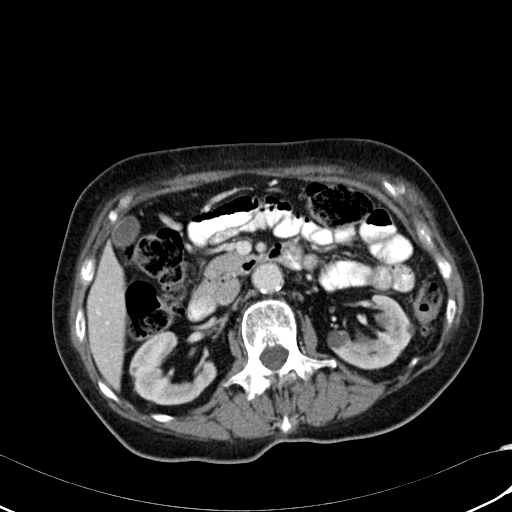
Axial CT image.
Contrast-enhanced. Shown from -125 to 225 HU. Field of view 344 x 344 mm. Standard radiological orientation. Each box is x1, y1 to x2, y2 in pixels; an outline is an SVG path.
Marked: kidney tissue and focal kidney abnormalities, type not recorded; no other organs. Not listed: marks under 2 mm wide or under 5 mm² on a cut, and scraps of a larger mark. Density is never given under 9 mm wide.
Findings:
Right kidney tissue: x1=128 y1=330 x2=218 y2=407. Left kidney tissue: outline M376 295H383L392 299L402 308L409 321L407 331L412 337L410 339V342L390 365L382 368H361L344 361L332 349L343 345L349 340L359 343L370 342L375 337L376 333L383 325L377 310L371 303L372 298Z; the slice crosses its interpolar region.
Right renal lesion, at x1=132 y1=367 x2=137 y2=373; seen only at its margin on this cut. The left kidney has a lesion of 16 by 12 mm, medial part, at x1=325 y1=330 x2=351 y2=350; average density 15 HU, near water density, darker than the nearby kidney tissue (about 105 HU). The left kidney has a lesion of 10 by 6 mm, lateral part, at x1=406 y1=321 x2=417 y2=337.